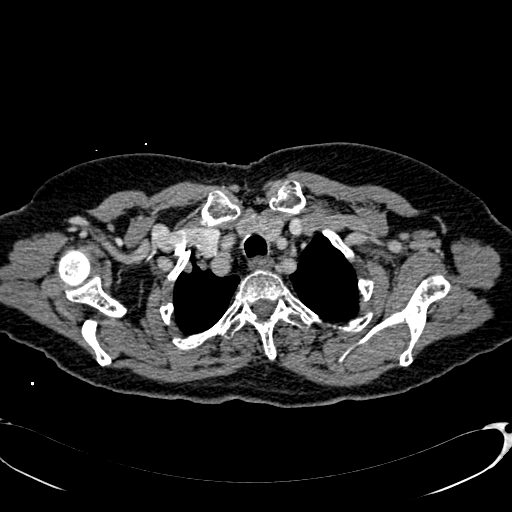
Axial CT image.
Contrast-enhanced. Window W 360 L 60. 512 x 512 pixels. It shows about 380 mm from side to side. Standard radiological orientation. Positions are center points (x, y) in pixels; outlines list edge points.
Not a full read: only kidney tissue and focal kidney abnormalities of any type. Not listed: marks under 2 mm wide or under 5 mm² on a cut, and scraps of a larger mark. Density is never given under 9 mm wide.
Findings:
No kidney is on this slice, which lies about 24 cm above the level of the kidneys.